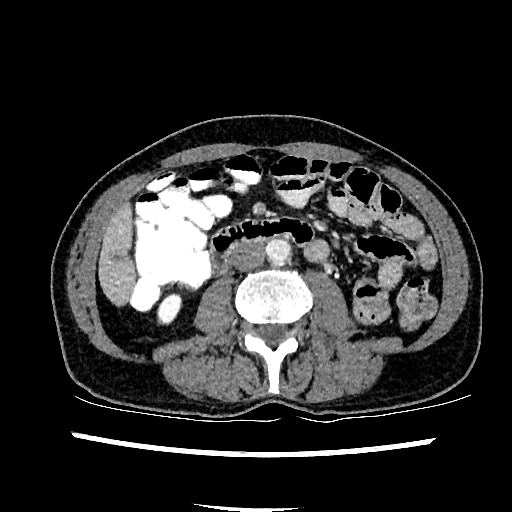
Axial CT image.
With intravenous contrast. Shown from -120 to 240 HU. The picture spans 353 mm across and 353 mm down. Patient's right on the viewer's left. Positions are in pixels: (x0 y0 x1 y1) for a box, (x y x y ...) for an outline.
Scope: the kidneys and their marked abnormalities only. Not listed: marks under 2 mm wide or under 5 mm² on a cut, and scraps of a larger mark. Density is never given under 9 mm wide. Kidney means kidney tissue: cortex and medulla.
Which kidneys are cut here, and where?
Right kidney tissue: (156 292 183 325); the slice crosses its lower pole. The left kidney is not seen on this cut.
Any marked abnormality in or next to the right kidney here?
No. The right kidney shows no marked focal lesion here.
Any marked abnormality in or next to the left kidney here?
No.